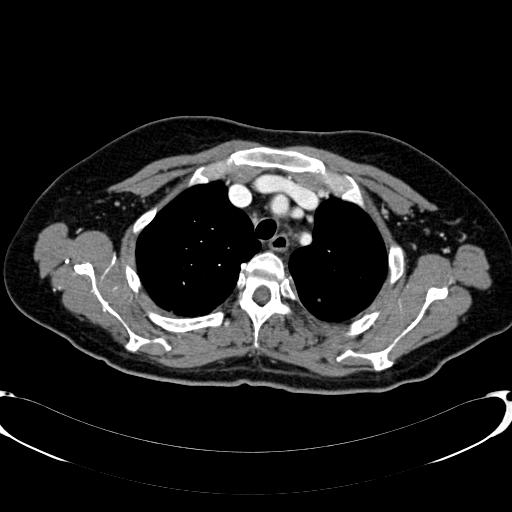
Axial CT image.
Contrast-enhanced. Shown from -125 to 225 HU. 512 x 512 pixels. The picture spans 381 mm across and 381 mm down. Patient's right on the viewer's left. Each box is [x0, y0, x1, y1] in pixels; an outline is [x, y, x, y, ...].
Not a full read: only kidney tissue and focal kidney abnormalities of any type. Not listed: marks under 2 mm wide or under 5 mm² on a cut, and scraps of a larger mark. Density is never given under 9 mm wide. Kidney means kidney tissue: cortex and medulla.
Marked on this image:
No kidney is on this slice, which lies roughly 17 cm above the level of the kidneys.